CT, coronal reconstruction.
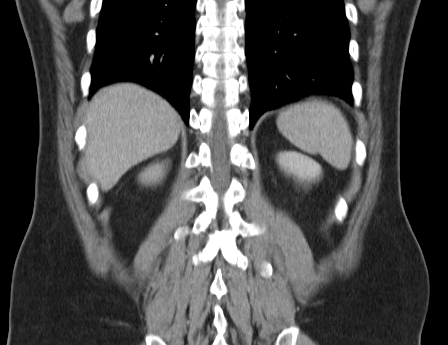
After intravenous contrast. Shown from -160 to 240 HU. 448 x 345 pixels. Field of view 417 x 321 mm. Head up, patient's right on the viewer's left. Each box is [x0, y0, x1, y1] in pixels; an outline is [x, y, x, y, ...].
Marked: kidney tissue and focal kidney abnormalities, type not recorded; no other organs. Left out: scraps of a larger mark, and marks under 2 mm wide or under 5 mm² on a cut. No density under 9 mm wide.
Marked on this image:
The right renal parenchyma is at [136, 162, 168, 186]. Left kidney tissue: [276, 149, 322, 184].
No focal abnormality is recorded in either kidney on this cut.